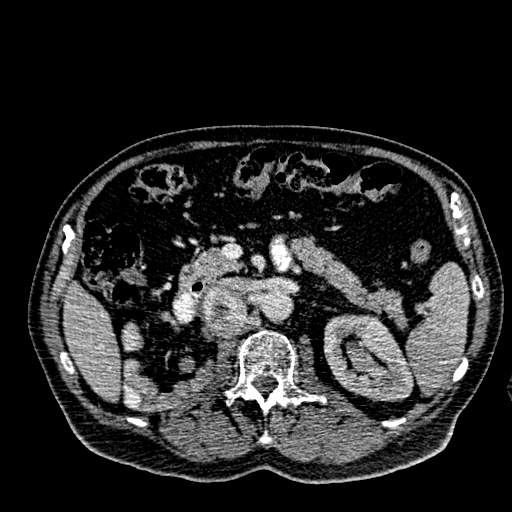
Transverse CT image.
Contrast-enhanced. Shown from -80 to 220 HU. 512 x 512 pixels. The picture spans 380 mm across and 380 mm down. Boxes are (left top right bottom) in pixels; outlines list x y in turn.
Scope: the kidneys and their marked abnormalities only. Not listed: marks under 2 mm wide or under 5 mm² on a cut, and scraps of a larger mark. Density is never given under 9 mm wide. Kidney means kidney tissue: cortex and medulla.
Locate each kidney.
The right renal parenchyma is at (199 286 249 338); the outlined structure lies near the midline and may not be kidney. Left kidney (323 313 416 403).
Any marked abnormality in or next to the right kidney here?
No. The right kidney shows no marked focal abnormality here.
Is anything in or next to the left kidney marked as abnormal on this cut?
No. No focal abnormality is recorded in the left kidney on this cut.